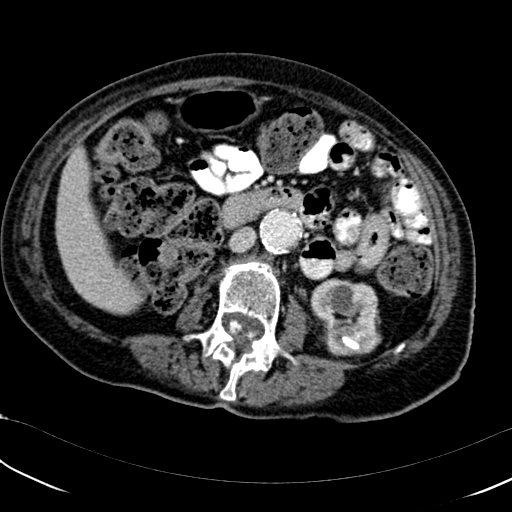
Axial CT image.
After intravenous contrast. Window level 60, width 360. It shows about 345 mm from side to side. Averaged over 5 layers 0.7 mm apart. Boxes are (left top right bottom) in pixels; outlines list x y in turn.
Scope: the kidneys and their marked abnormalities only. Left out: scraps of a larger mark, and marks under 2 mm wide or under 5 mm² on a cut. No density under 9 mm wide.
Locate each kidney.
No right kidney on this image. Left kidney (308 277 381 358); the slice crosses its lower third.
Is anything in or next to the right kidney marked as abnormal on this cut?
No.
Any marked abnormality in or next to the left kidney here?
Yes. 19 x 14 mm abnormality of the left kidney, anterior part, at (329 284 352 314); mean about 15 HU, near water density.